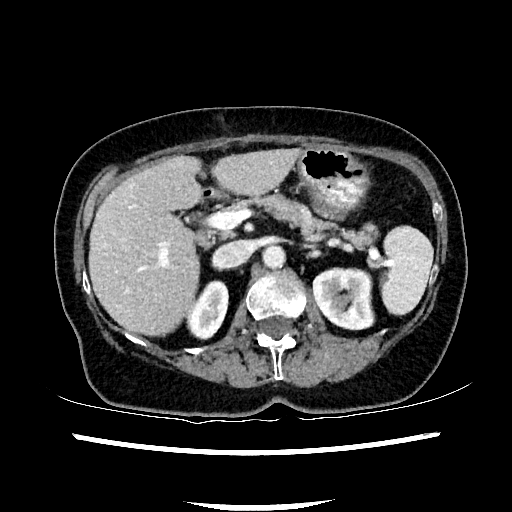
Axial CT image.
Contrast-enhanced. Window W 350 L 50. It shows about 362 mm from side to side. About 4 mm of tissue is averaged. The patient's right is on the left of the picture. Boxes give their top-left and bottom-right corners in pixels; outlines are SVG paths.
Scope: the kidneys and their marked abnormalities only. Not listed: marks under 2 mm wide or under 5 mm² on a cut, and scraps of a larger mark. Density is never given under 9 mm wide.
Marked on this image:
Right kidney x1=185 y1=279 x2=231 y2=341; the slice crosses its upper third. The left renal parenchyma is at x1=311 y1=268 x2=376 y2=333, at the level of its upper third.
No abnormality is recorded in either kidney on this cut.